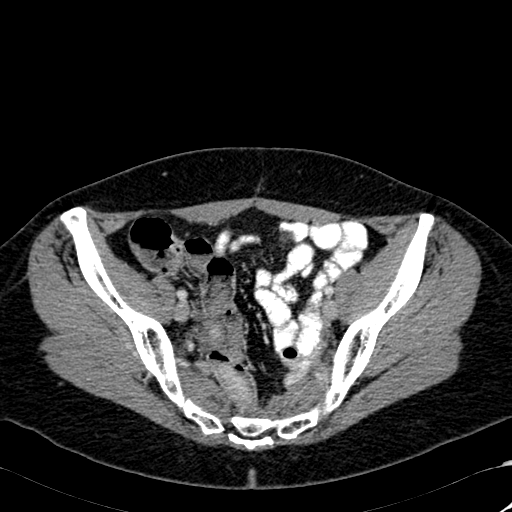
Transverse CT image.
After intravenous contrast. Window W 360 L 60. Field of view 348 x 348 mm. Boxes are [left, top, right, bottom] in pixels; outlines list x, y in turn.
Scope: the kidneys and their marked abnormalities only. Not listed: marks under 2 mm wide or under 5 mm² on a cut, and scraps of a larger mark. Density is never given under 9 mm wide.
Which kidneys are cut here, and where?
The slice lies below the level of the kidneys, by about 7 cm; no kidney tissue is cut.
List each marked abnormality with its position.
None.